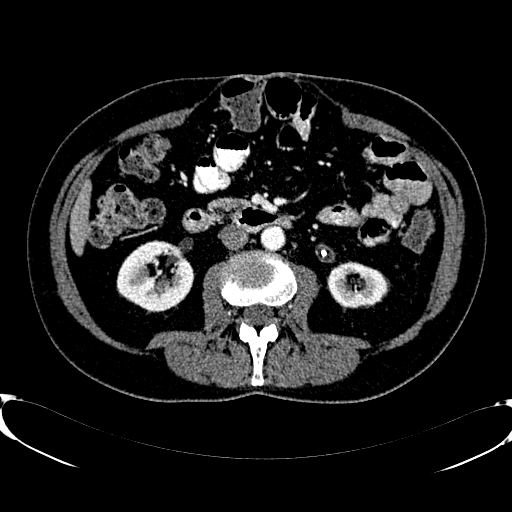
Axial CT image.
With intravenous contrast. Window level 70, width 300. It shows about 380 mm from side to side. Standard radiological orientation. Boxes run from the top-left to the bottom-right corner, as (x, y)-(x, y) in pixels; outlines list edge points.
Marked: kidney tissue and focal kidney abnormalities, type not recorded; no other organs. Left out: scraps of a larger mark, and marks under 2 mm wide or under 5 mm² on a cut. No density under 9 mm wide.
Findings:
Right kidney tissue: (115, 239)-(196, 313). The left renal parenchyma is at (326, 260)-(390, 309), cut through its lower pole.
No focal abnormality is marked in either kidney on this image.